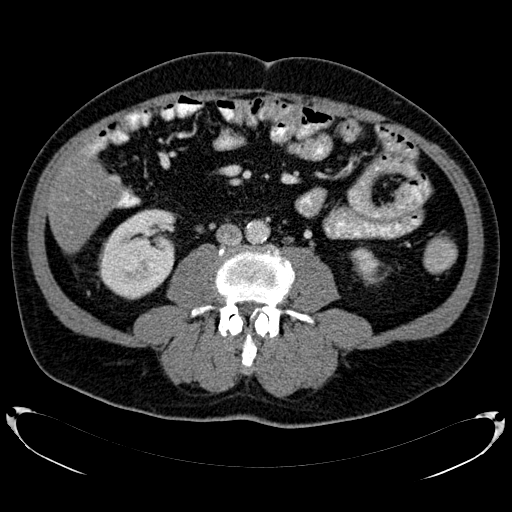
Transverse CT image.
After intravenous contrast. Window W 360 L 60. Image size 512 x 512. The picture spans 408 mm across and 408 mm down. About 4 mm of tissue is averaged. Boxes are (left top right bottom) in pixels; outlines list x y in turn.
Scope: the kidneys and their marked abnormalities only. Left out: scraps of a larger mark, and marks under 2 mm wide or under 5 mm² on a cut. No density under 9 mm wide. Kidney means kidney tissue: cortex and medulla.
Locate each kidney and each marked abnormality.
Right kidney (100 208 175 301); the slice crosses its interpolar region. Left kidney tissue: (350 245 379 276), cut through its lower pole.
No focal abnormality is marked in either kidney on this image.